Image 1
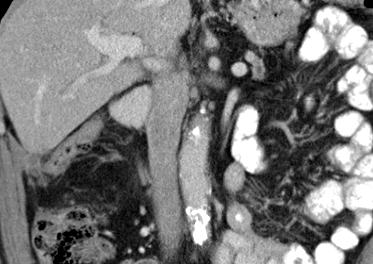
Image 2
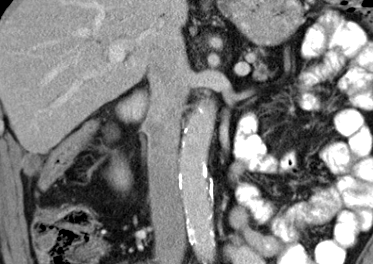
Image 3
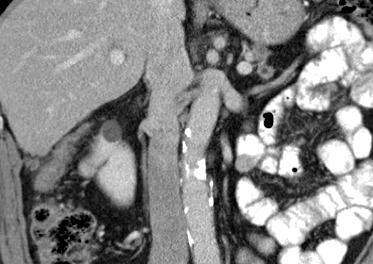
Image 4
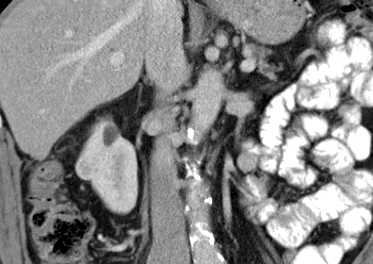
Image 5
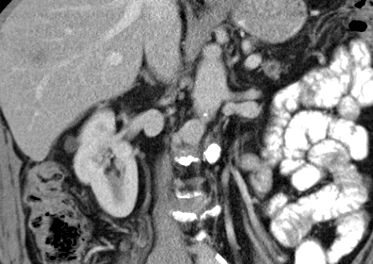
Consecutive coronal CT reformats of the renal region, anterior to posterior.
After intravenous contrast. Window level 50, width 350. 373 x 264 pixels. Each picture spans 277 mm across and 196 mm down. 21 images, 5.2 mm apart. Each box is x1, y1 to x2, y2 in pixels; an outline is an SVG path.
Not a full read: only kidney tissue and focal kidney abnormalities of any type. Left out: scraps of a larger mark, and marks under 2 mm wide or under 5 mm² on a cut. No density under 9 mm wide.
The right kidney comes into view on image 2. The right kidney has an abnormality of 10 x 7 mm, anterior lower pole, on images 3 to 4, widest on image 4 at x1=78 y1=165 x2=94 y2=177. Abnormality of the right kidney, anterior mid portion, 17 x 16 mm, on images 2 to 4, widest on image 3 at x1=100 y1=119 x2=123 y2=144; attenuation near 10 HU, close to water in density. Another abnormality on the right continues beyond image 5.
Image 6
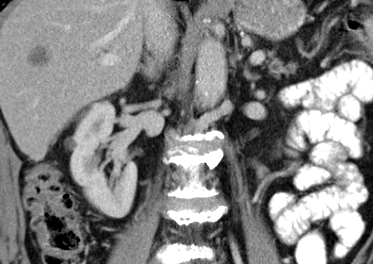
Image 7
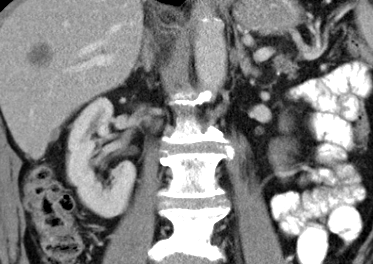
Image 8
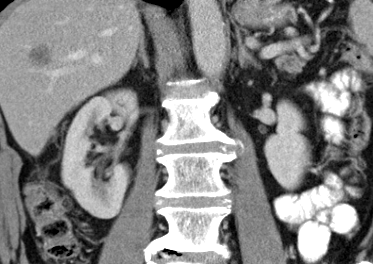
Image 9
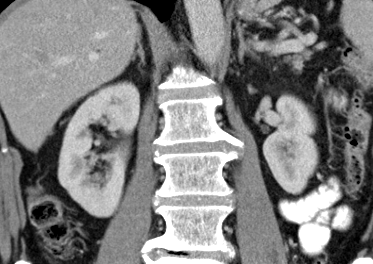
The left kidney comes into view on image 7. On image 9, right kidney x1=56 y1=80 x2=142 y2=220 and left kidney x1=260 y1=92 x2=319 y2=196. Abnormality of the right kidney, anterolateral mid portion, 11 x 10 mm, seen from image 5 to 6; on image 5 it is at x1=64 y1=137 x2=79 y2=153; attenuation near 5 HU, close to water in density.
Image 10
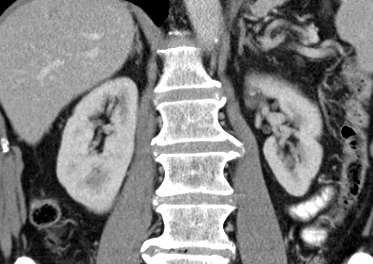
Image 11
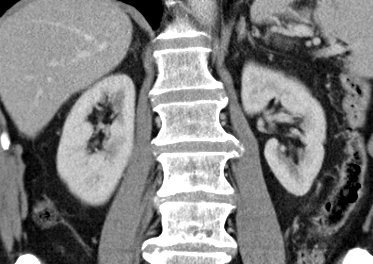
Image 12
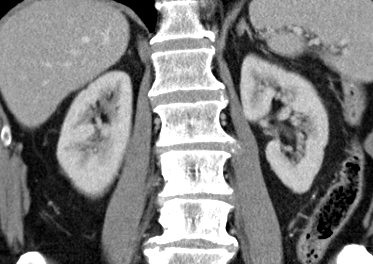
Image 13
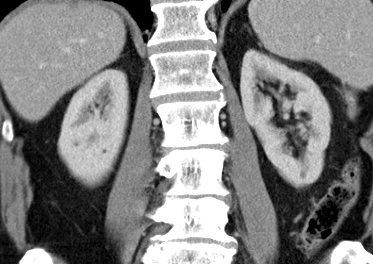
On image 13, right kidney x1=56 y1=67 x2=130 y2=184 and left kidney x1=238 y1=47 x2=333 y2=189.
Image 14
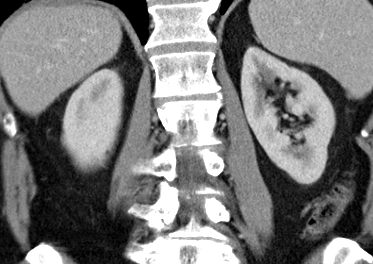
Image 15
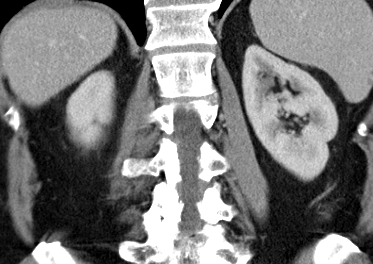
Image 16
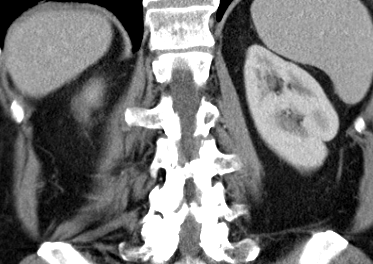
On image 16, right kidney x1=82 y1=82 x2=104 y2=108 and left kidney x1=242 y1=43 x2=341 y2=171. Right kidney: last seen on image 16.
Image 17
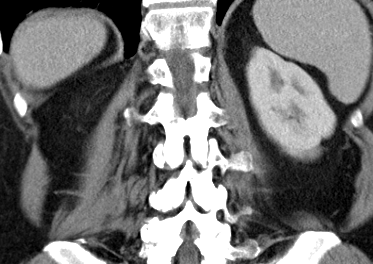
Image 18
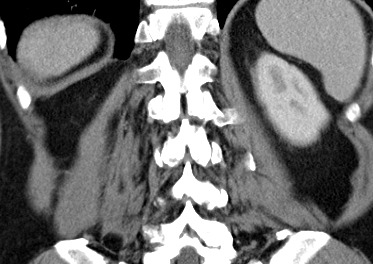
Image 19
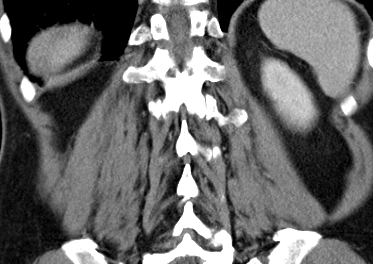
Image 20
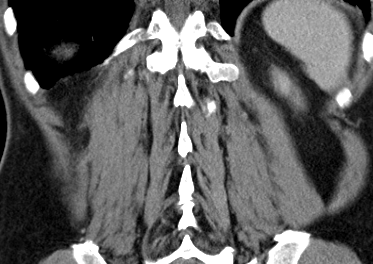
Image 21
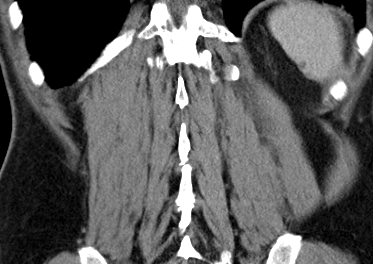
Images 17 to 21: no abnormality recorded. The left kidney ends on image 20.
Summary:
Right kidney: about 12 cm long, about 180 mL of kidney tissue, three marked abnormalities seen on these images.
The left kidney measures about 12.5 cm from pole to pole (tissue volume about 180 mL), with no marked abnormalities.